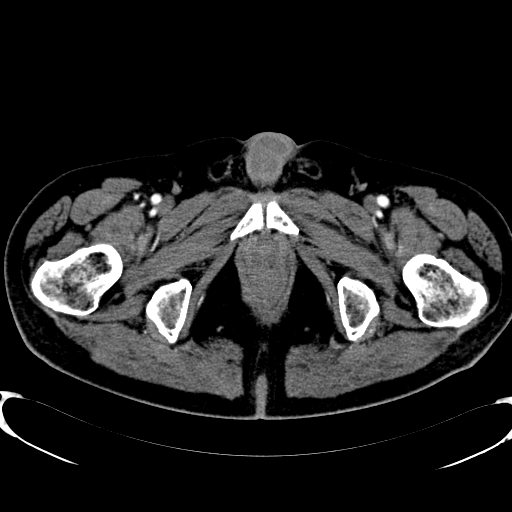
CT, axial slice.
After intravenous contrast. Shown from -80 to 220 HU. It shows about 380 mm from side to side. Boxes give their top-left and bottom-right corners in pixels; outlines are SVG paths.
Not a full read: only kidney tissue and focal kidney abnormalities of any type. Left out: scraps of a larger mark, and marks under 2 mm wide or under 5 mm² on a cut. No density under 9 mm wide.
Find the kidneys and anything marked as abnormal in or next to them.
The slice lies below the level of the kidneys, by about 23 cm; no kidney tissue is cut.